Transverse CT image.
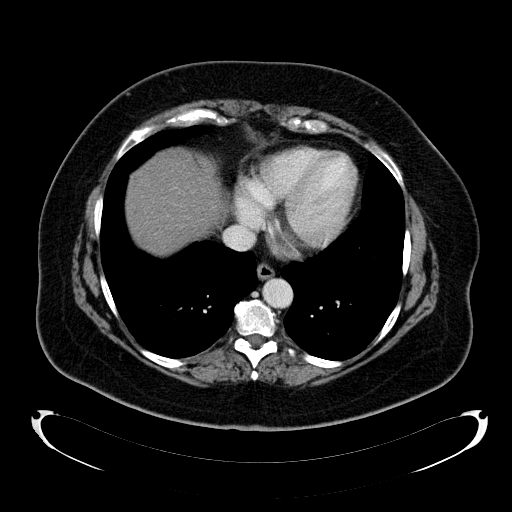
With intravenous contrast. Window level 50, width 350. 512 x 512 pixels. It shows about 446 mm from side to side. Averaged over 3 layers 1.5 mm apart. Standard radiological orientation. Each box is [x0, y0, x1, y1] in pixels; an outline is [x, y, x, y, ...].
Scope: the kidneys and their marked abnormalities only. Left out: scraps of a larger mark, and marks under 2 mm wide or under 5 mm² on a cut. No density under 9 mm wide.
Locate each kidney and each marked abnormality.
The slice lies above the level of the kidneys, by about 8 cm; no kidney tissue is cut.